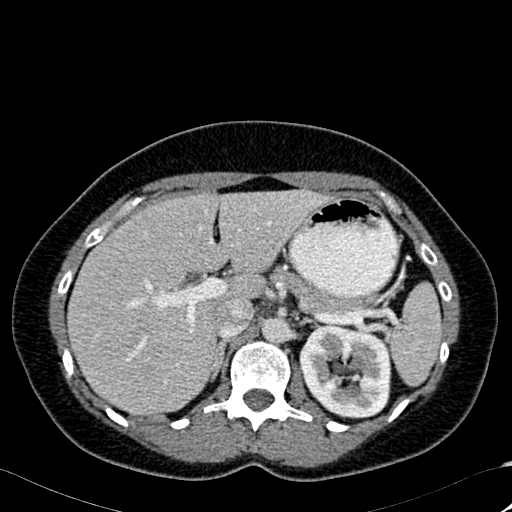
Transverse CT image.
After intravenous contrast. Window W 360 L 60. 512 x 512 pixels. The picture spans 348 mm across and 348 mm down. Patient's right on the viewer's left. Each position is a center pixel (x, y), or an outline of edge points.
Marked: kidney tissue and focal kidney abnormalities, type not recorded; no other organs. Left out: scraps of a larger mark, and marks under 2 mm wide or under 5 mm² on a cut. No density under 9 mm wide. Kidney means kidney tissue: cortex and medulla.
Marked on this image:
The right kidney is not seen on this cut. Left kidney tissue: outline (324, 326) (339, 327) (376, 337) (380, 339) (385, 345) (390, 361) (390, 390) (388, 402) (383, 409) (376, 415) (369, 417) (353, 418) (335, 414) (321, 404) (306, 386) (304, 371) (302, 370) (302, 362) (300, 361) (300, 354) (311, 335) (315, 331).
No focal abnormality is marked in the left kidney on this image.